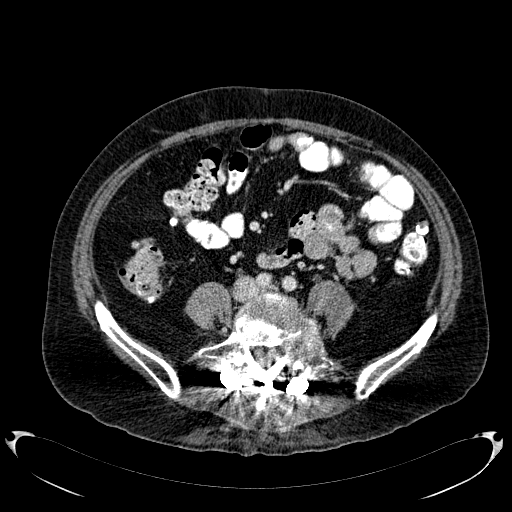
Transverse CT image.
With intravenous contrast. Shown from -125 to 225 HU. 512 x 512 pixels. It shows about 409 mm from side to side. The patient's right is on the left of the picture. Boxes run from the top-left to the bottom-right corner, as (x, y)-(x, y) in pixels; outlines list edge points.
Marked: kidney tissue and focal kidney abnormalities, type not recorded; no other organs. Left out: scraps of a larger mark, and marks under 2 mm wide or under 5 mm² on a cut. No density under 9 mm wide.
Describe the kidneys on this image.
No kidney is on this slice, which lies roughly 4 cm below the level of the kidneys.